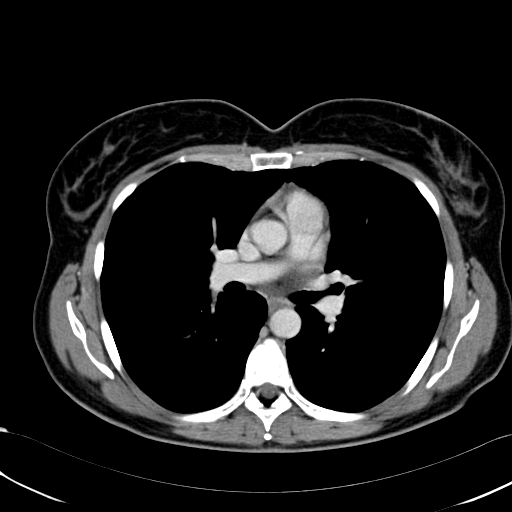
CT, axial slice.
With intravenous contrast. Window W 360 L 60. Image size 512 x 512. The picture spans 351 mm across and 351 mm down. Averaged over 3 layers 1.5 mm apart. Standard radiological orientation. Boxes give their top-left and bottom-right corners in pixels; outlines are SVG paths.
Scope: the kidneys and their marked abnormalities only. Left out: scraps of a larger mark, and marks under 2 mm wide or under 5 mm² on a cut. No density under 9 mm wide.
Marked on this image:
No kidney is on this slice, which lies roughly 12 cm above the level of the kidneys.